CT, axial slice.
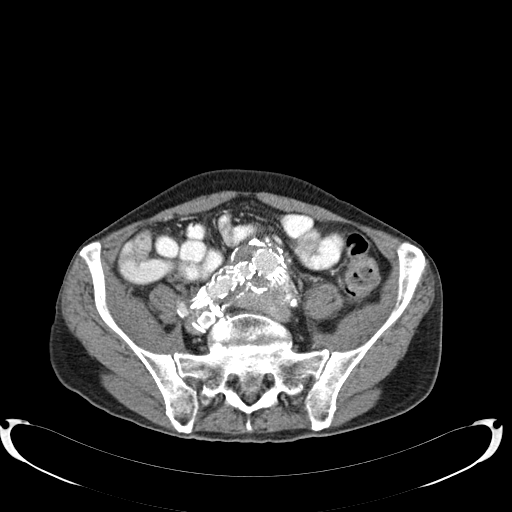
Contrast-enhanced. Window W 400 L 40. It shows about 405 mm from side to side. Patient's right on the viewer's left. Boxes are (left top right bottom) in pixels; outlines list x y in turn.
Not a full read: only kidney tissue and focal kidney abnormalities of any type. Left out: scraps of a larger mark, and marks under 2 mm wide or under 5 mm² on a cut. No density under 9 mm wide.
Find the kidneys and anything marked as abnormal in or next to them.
This slice is roughly 6 cm below the level of the kidney and shows no kidney.